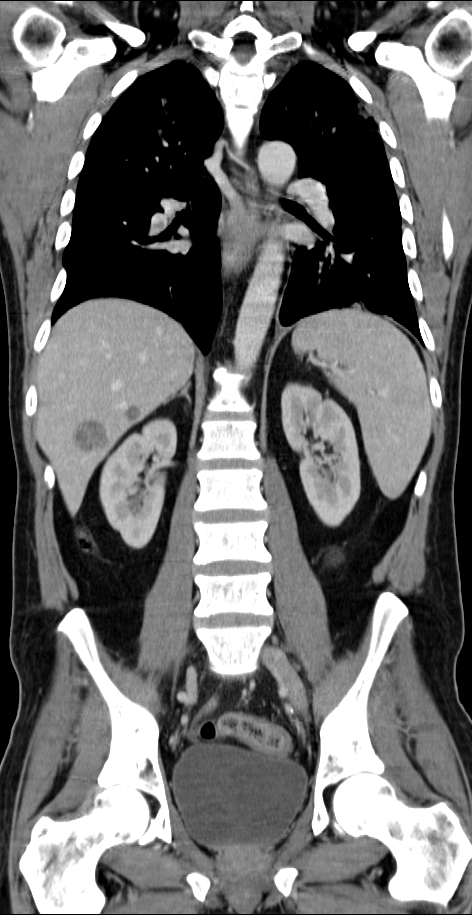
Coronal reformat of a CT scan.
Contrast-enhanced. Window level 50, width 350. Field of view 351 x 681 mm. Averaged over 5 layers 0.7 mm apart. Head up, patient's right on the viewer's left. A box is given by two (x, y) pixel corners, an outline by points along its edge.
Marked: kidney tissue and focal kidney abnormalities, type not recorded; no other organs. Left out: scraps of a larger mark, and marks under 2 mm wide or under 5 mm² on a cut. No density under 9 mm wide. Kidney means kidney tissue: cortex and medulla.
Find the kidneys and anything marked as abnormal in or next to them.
Right kidney tissue: outline (164, 418) (171, 421) (175, 426) (177, 433) (176, 451) (169, 460) (168, 464) (165, 466) (161, 466) (159, 464) (155, 452) (150, 454) (145, 462) (144, 468) (139, 475) (138, 480) (135, 483) (129, 495) (130, 499) (135, 505) (140, 504) (142, 502) (143, 493) (147, 486) (153, 482) (158, 474) (163, 475) (164, 502) (160, 512) (159, 520) (157, 522) (152, 537) (147, 545) (138, 549) (129, 546) (125, 542) (121, 535) (110, 525) (106, 517) (100, 497) (101, 475) (108, 458) (126, 438) (133, 433) (139, 433) (144, 426) (149, 422) (161, 420). Left kidney tissue: outline (292, 383) (297, 383) (299, 385) (304, 386) (311, 386) (324, 399) (329, 398) (335, 401) (348, 415) (355, 431) (360, 463) (361, 493) (358, 501) (350, 514) (339, 526) (326, 525) (320, 519) (309, 502) (307, 494) (302, 485) (300, 475) (301, 455) (289, 445) (288, 439) (285, 435) (284, 427) (282, 425) (282, 393) (286, 386).
No abnormality is recorded in either kidney on this cut.